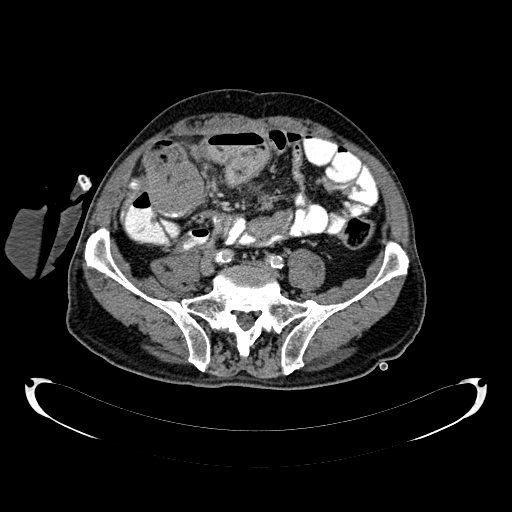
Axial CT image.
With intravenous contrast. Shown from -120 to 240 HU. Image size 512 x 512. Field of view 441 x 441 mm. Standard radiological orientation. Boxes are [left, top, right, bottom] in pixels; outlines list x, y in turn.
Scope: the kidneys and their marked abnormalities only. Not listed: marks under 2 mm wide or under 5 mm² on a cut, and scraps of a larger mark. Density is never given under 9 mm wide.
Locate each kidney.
This slice is less than 3 cm below the level of the kidneys and shows no kidney.
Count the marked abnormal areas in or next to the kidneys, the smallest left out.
None.